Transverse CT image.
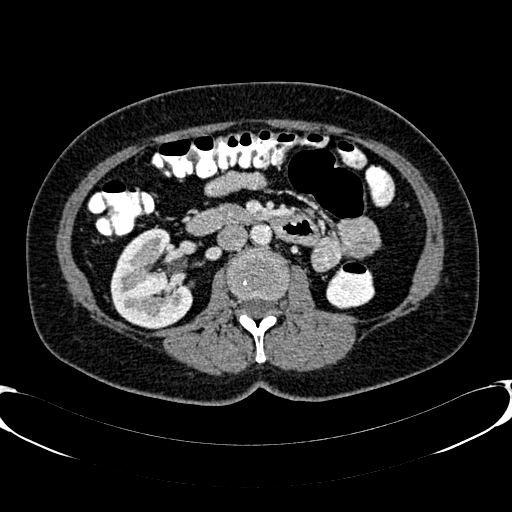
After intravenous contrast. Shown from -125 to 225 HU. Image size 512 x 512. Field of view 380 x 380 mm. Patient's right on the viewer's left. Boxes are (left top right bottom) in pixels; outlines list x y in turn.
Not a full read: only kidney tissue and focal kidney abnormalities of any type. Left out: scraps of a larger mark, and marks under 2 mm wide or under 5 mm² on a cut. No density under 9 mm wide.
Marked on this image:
Right kidney tissue: outline (153 229 163 229 167 231 170 235 170 243 167 250 164 252 165 254 150 265 148 270 151 273 162 272 167 275 169 283 167 289 169 294 175 288 184 285 191 285 194 293 194 302 191 309 174 324 160 329 147 329 146 327 142 326 135 326 122 318 117 313 114 307 111 294 112 277 120 254 135 237 146 231); the slice crosses its mid portion. The left kidney is absent.
No focal abnormality is marked in the right kidney on this image.